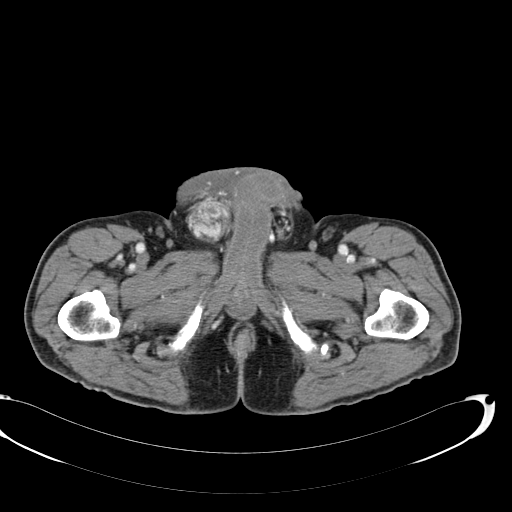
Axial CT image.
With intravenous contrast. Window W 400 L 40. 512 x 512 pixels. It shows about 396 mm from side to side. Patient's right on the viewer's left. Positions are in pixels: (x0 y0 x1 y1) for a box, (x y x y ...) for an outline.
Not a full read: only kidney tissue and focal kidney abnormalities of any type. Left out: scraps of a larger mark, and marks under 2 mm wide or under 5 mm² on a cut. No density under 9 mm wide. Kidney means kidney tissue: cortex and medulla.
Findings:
No kidney is on this slice, which lies about 23 cm below the level of the kidney.